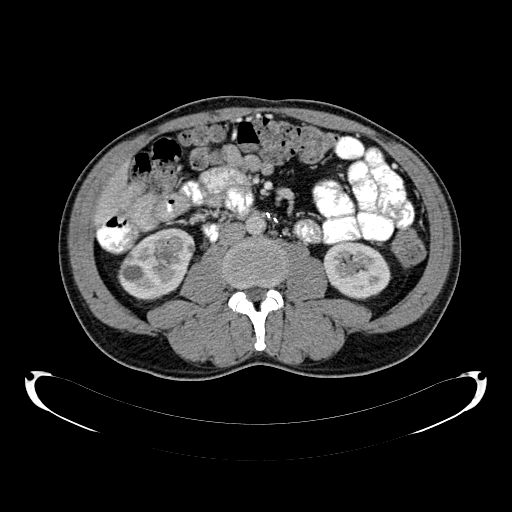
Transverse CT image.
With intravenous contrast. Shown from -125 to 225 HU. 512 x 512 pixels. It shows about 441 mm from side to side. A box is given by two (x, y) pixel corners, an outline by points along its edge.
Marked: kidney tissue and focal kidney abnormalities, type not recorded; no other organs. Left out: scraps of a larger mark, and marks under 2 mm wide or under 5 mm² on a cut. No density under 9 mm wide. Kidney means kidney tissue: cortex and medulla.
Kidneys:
The right renal parenchyma is at (116, 227)-(196, 302), at the level of its lower pole. The left renal parenchyma is at (322, 241)-(392, 300), at the level of its lower pole.
Focal lesion of the right kidney, lateral part, 17 mm, at (122, 264)-(144, 282); average density 25 HU, darker than the nearby kidney tissue (about 110 HU). The right kidney has a focal lesion of 8 mm, medial part, at (187, 243)-(198, 253).
The left kidney shows no marked focal lesion here.
Impression: two marked focal lesions on this image, the largest 17 mm on the right.